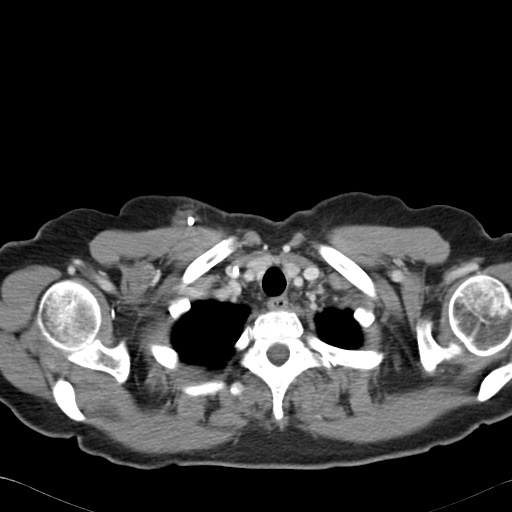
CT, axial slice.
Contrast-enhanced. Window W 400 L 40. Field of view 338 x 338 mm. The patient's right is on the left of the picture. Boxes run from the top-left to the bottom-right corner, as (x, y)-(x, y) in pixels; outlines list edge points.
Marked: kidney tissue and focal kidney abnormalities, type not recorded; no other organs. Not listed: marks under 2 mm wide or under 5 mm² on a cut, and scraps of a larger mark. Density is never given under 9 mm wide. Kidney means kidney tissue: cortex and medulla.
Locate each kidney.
No kidney is on this slice, which lies roughly 22 cm above the level of the kidneys.
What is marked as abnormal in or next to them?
None.